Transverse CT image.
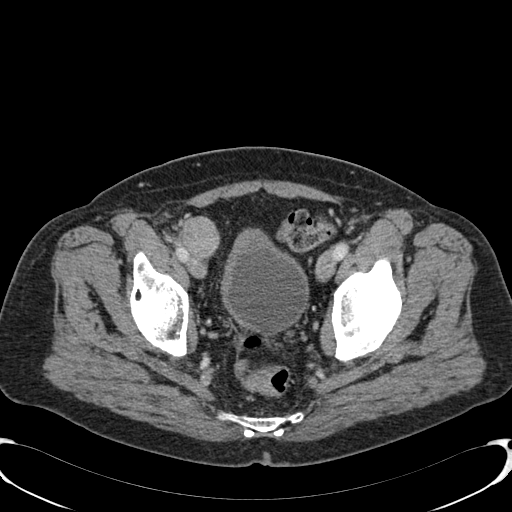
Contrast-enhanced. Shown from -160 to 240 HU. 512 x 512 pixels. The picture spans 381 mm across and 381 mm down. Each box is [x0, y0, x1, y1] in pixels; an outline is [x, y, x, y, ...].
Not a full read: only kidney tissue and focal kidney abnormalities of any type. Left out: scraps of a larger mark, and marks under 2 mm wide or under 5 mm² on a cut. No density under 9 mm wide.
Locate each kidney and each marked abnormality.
This slice is about 15 cm below the level of the kidneys and shows no kidney.